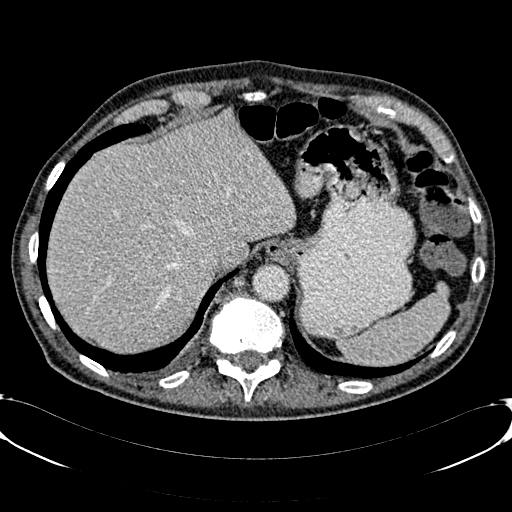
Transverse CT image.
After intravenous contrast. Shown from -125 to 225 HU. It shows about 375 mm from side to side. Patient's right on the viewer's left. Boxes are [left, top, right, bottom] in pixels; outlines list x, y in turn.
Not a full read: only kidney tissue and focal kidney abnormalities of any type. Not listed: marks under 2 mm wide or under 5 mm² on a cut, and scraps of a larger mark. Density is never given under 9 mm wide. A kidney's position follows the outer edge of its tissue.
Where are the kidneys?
No kidney is on this slice, which lies about 3 cm above the level of the kidneys.
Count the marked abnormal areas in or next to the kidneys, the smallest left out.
None.